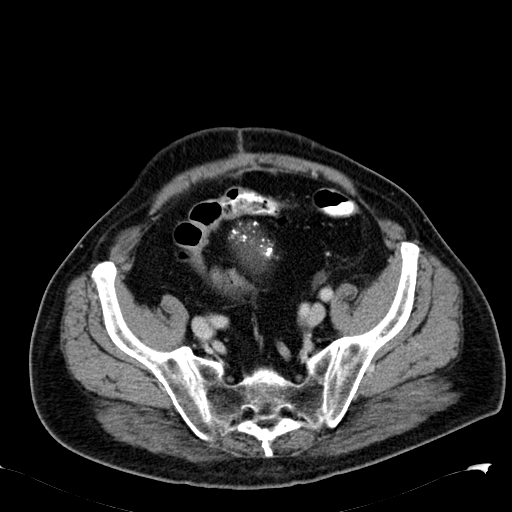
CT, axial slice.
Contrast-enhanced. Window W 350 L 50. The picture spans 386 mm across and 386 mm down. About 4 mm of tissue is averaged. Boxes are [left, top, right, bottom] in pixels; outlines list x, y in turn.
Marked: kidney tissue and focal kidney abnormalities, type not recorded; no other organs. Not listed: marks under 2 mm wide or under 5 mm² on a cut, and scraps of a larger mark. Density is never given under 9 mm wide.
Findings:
No kidney is on this slice, which lies about 7 cm below the level of the kidney.